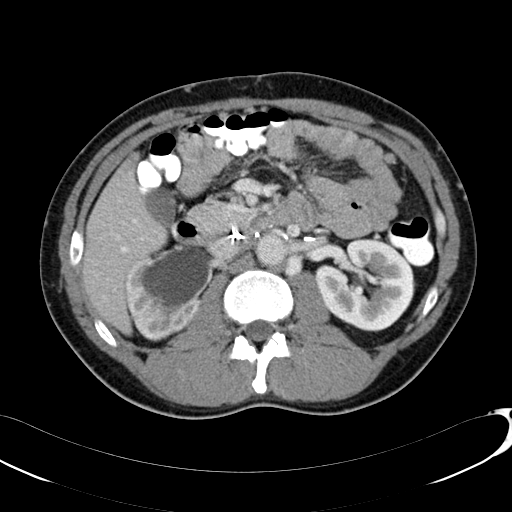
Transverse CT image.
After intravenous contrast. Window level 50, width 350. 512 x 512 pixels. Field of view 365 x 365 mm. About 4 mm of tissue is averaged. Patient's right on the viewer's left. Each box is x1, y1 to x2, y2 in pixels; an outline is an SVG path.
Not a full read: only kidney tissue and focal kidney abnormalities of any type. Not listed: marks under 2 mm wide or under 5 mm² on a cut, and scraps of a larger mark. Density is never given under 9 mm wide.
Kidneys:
Right kidney tissue: outline M144 258L152 259L153 264L145 271L142 282L143 287L147 293L157 297L163 308L171 309L183 303L192 301H195L197 305V310L183 329L171 334L166 338L156 340L144 337L139 331L130 312L127 301V275L129 271L139 261H141Z, at the level of its interpolar region. Left kidney tissue: outline M359 240L382 241L383 243L389 244L410 265L412 269V275L414 276V293L412 294L410 304L408 305L404 313L390 327L384 328L383 330H363L362 328L356 327L355 325L350 323H346L345 321L335 316L333 313H331L327 305L325 304L324 298L320 292V286L318 285L316 275L318 268L327 265L328 267L338 269L340 272H342L346 276L347 285H349V287L361 289L362 294L367 299L369 300L372 298L375 294L376 289L380 287L379 277L368 267L362 269L356 267L351 261V258L348 254V245L353 241Z, at the level of its interpolar region.
No lesion is recorded in either kidney on this cut.